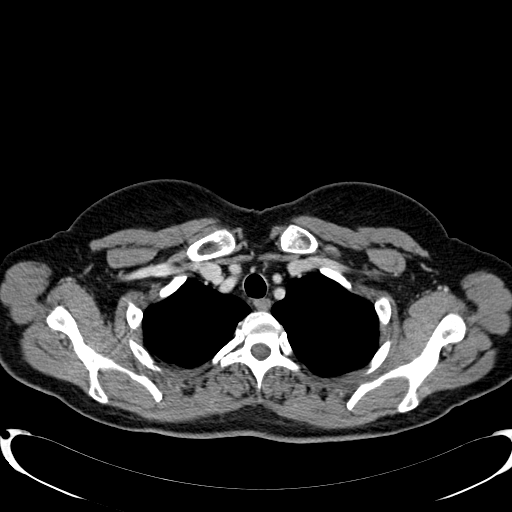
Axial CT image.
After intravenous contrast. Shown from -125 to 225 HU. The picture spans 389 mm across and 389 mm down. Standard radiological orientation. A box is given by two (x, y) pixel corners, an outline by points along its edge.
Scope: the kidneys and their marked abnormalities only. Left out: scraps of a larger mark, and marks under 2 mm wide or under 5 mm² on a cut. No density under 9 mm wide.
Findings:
No kidney is on this slice, which lies about 22 cm above the level of the kidneys.